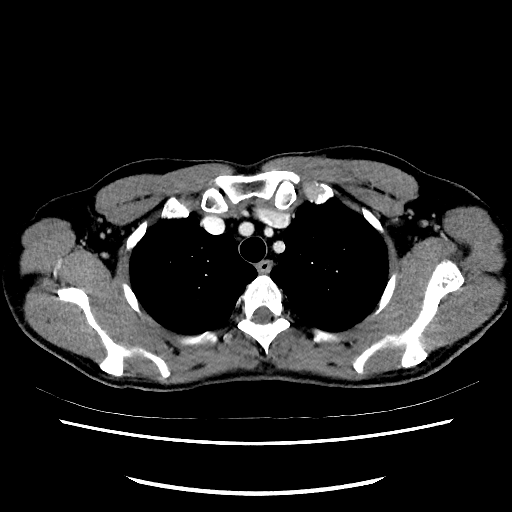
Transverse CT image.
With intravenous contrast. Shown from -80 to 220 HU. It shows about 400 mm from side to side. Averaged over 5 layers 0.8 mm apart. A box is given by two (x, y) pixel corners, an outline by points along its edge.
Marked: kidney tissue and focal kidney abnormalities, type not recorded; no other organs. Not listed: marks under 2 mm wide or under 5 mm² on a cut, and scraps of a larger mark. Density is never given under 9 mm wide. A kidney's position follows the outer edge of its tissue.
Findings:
The slice lies above the level of the kidneys, by roughly 24 cm; no kidney tissue is cut.